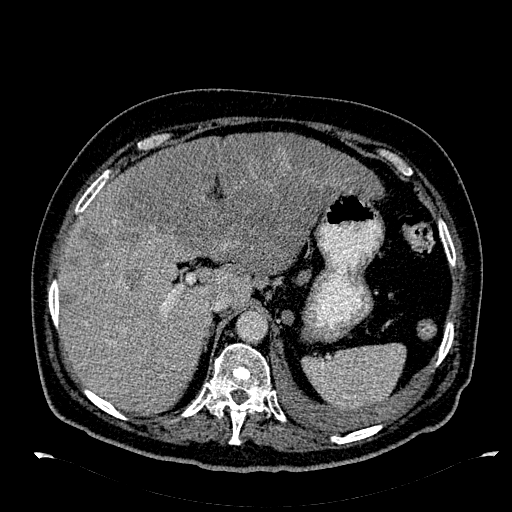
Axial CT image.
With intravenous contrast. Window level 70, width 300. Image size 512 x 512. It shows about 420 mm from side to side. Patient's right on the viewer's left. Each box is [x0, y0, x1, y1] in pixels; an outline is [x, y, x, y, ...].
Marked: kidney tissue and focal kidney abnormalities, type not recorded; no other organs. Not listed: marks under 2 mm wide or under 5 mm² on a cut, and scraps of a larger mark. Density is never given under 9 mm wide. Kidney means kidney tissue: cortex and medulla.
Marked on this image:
This slice is less than 3 cm above the level of the kidneys and shows no kidney.